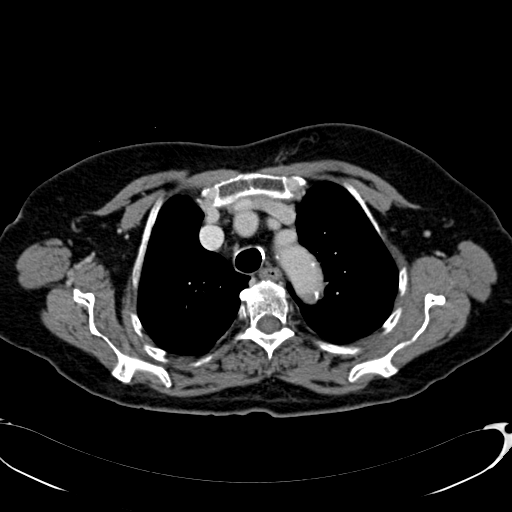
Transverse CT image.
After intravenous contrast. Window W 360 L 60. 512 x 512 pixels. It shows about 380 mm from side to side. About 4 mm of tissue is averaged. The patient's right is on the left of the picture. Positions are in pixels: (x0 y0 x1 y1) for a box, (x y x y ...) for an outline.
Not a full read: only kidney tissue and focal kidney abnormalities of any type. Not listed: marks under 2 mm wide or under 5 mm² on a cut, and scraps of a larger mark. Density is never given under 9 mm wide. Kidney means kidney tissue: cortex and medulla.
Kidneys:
No kidney is on this slice, which lies about 21 cm above the level of the kidneys.